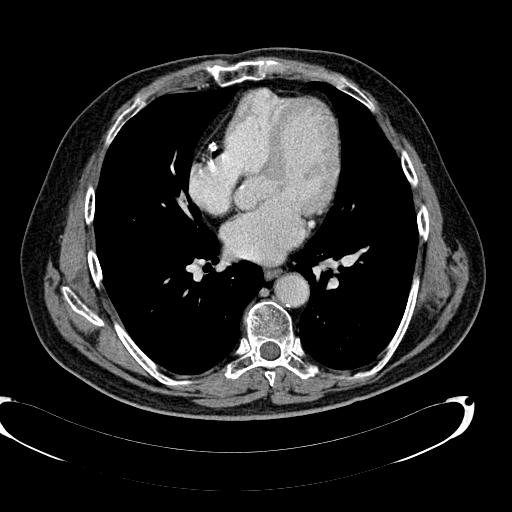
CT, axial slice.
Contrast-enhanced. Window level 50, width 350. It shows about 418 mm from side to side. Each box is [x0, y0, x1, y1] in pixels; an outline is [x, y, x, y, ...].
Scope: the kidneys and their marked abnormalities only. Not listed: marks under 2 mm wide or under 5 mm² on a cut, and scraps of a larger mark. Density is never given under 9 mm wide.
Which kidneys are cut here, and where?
No kidney is on this slice, which lies about 12 cm above the level of the kidneys.
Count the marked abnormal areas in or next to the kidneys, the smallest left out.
None.